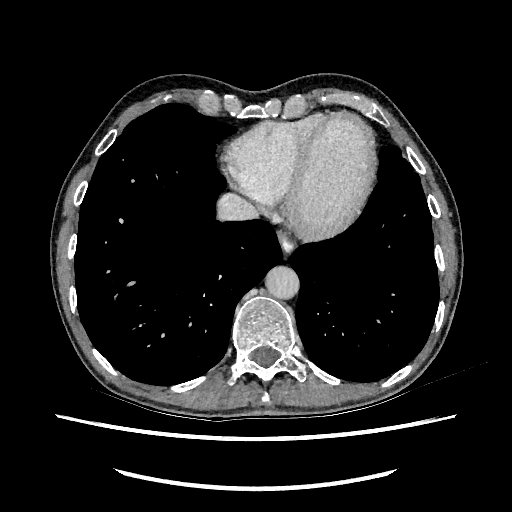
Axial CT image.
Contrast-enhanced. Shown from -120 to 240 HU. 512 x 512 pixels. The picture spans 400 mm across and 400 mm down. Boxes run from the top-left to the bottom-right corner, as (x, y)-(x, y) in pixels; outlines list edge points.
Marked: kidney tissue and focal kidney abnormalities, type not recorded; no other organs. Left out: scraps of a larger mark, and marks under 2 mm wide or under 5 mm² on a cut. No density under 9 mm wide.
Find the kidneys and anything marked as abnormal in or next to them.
No kidney is on this slice, which lies roughly 3 cm above the level of the kidneys.